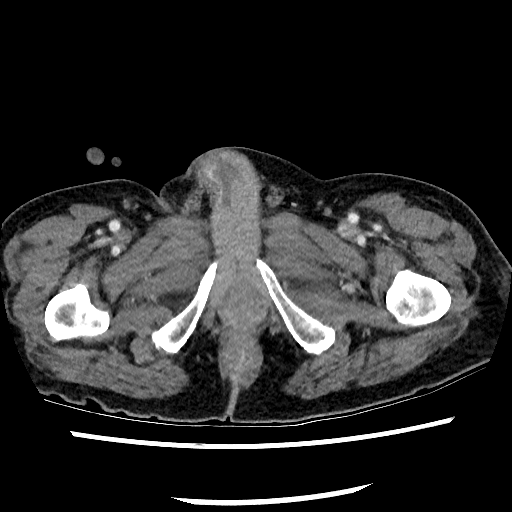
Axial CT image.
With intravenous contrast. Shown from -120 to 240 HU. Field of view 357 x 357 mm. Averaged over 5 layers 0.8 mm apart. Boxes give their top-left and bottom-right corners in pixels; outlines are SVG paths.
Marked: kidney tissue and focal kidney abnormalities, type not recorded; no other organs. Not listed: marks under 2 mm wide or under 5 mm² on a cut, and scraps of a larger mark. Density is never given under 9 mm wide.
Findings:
This slice is about 17 cm below the level of the kidneys and shows no kidney.